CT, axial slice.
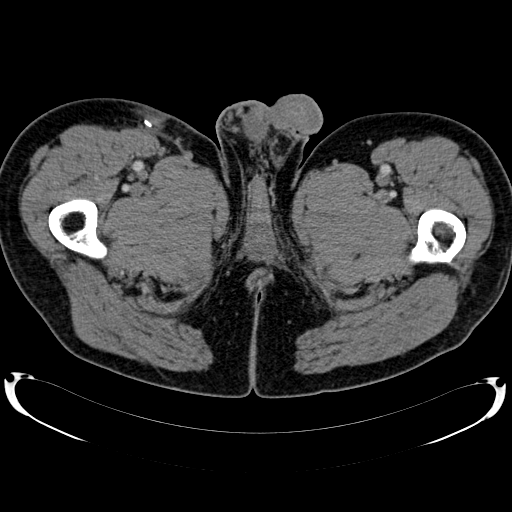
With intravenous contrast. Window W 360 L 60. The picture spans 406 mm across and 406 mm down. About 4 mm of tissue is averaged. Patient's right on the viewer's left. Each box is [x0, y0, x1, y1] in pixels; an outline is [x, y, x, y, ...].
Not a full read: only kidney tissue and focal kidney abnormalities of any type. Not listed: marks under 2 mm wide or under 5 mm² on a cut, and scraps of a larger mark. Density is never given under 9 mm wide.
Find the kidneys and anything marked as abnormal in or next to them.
The slice lies below the level of the kidneys, by about 26 cm; no kidney tissue is cut.